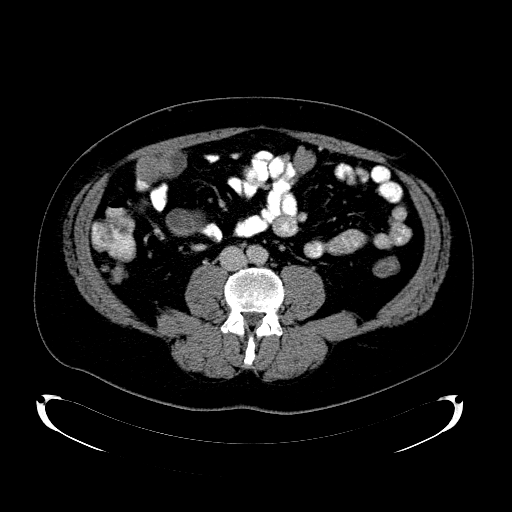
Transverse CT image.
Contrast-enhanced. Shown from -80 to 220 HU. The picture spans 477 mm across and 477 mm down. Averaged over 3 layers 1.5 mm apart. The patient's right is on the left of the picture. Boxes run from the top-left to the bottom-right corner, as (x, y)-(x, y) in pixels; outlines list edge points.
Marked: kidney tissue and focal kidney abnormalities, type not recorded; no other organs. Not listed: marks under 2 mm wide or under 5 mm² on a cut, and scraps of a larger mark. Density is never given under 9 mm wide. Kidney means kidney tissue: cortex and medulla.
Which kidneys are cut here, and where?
The slice lies below the level of the kidneys, by about 3 cm; no kidney tissue is cut.
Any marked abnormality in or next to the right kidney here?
No.
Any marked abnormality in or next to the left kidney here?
No.